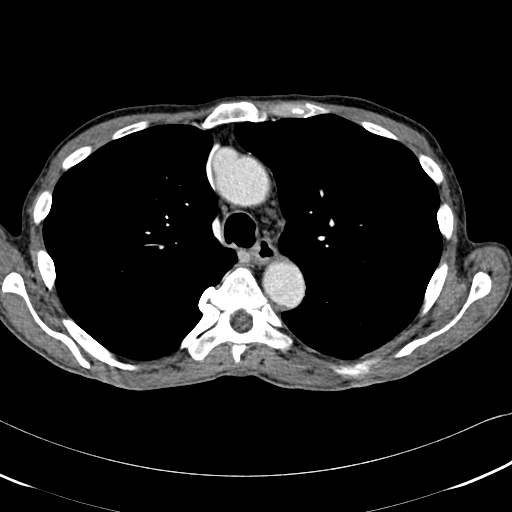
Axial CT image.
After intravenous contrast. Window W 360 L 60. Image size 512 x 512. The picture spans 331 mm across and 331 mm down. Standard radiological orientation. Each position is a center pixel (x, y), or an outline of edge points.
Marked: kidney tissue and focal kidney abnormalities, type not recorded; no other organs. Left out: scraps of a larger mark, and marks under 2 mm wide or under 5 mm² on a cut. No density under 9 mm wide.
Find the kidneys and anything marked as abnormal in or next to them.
The slice lies above the level of the kidneys, by roughly 15 cm; no kidney tissue is cut.